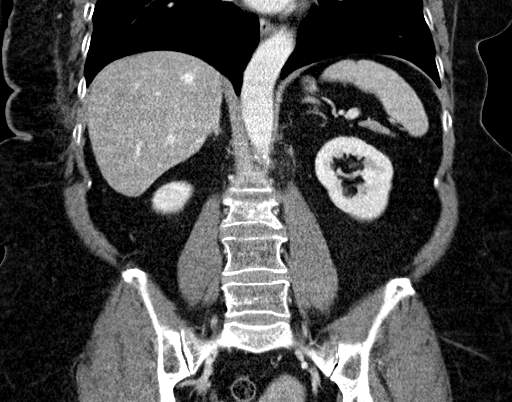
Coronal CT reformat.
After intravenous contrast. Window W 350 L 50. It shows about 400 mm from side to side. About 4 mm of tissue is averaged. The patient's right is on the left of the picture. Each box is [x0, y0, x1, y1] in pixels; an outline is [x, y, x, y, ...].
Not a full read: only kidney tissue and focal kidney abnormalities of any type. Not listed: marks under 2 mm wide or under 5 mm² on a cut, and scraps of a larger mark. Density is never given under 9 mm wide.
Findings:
Right kidney [153, 180, 192, 214]. Left kidney [313, 136, 395, 222].
No focal abnormality is recorded in either kidney on this cut.